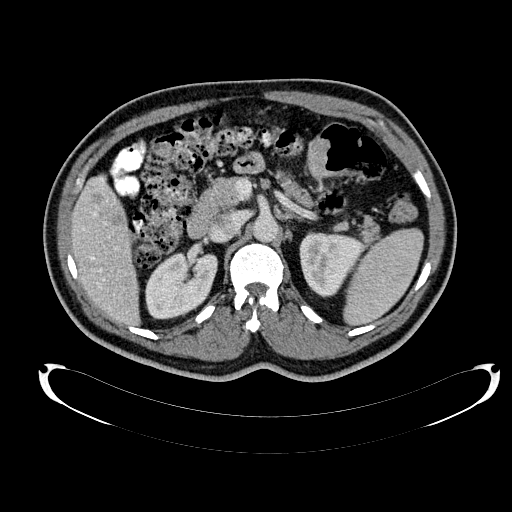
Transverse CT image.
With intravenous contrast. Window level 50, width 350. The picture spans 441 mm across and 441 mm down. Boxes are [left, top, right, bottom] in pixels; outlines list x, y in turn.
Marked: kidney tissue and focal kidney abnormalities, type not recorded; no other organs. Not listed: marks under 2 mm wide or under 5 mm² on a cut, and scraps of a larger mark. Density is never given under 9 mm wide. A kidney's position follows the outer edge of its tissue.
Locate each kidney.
Right kidney tissue: outline [178, 254, 184, 255, 185, 258, 188, 260, 187, 275, 182, 281, 185, 284, 187, 284, 193, 279, 193, 267, 198, 258, 207, 254, 213, 255, 216, 258, 215, 279, 212, 283, 208, 295, 200, 305, 183, 313, 185, 315, 179, 315, 178, 317, 166, 319, 157, 319, 152, 316, 147, 307, 147, 285, 154, 271, 166, 260], cut through its middle third. Left kidney tissue: outline [313, 233, 319, 233, 326, 236, 347, 237, 363, 242, 365, 245, 365, 250, 360, 255, 350, 272, 346, 275, 337, 292, 329, 296, 316, 293, 309, 286, 308, 282, 305, 279, 301, 265, 300, 247, 304, 239], cut through its upper third.
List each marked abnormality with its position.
No lesion is recorded in either kidney on this cut.